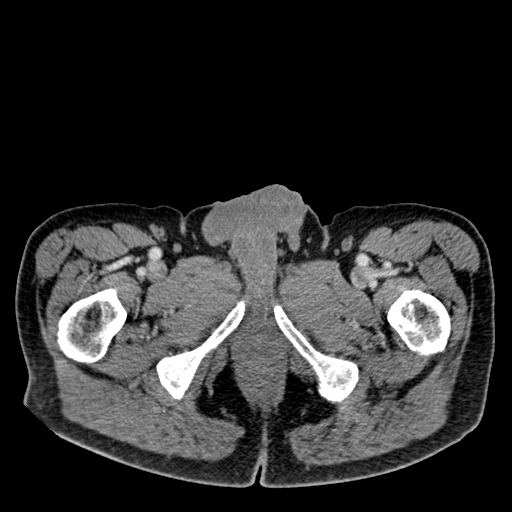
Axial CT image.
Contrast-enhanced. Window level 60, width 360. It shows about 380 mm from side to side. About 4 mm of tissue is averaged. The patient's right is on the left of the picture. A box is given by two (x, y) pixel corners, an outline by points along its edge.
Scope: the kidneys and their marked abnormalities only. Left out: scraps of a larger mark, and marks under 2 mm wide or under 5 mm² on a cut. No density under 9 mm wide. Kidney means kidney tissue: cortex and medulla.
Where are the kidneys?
No kidney is on this slice, which lies roughly 21 cm below the level of the kidney.
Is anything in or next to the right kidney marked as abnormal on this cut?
No.
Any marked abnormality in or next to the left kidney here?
No.